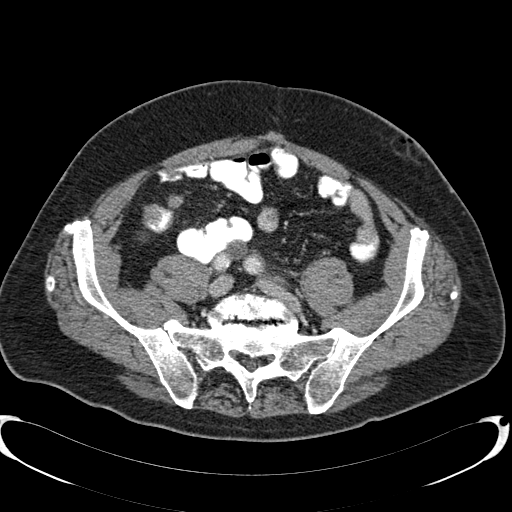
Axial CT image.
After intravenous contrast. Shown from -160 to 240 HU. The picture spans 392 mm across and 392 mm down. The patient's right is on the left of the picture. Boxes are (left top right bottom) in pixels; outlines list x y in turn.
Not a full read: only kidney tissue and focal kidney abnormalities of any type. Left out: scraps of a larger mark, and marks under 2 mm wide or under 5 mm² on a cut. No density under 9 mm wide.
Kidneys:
The slice lies below the level of the kidneys, by roughly 5 cm; no kidney tissue is cut.